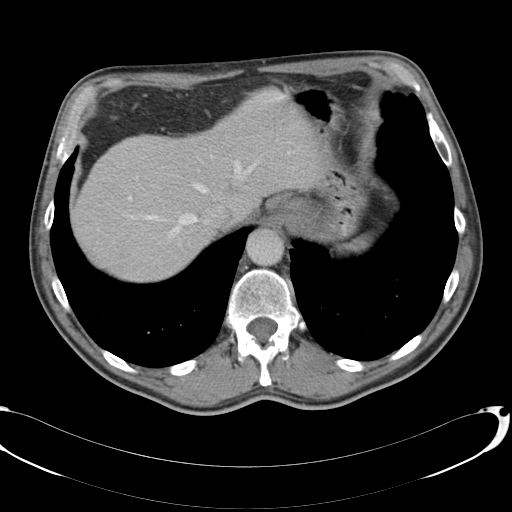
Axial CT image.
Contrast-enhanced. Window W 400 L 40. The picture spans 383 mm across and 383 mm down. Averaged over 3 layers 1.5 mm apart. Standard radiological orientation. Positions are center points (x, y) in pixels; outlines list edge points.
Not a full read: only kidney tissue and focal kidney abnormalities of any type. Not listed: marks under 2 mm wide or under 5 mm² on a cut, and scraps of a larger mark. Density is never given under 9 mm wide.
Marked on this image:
The slice lies above the level of the kidneys, by roughly 3 cm; no kidney tissue is cut.